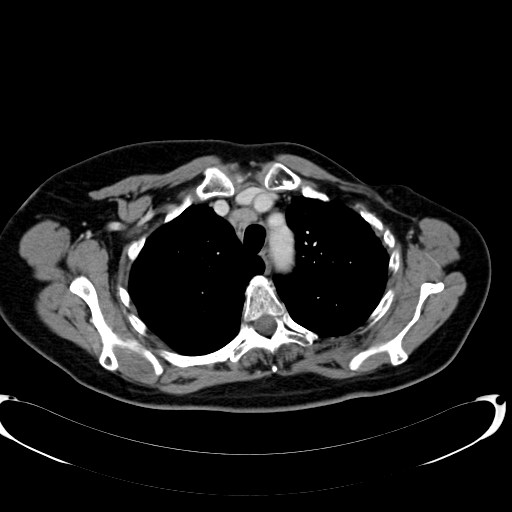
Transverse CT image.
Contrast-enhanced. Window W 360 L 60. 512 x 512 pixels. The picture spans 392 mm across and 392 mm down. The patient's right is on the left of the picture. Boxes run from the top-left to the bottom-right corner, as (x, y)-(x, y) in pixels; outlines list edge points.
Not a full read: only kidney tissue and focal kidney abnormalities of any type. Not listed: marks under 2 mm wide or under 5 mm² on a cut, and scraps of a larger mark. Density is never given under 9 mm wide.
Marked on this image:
No kidney is on this slice, which lies about 21 cm above the level of the kidneys.